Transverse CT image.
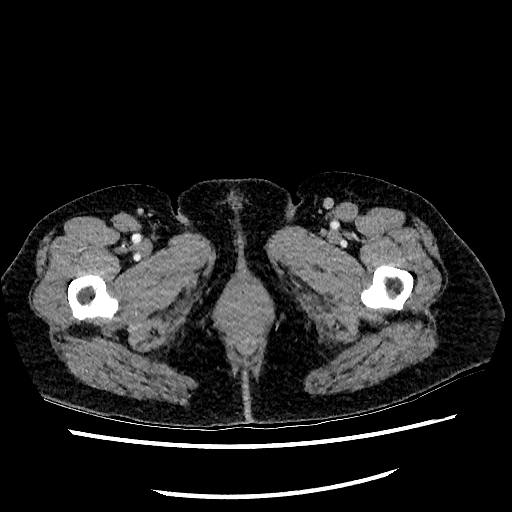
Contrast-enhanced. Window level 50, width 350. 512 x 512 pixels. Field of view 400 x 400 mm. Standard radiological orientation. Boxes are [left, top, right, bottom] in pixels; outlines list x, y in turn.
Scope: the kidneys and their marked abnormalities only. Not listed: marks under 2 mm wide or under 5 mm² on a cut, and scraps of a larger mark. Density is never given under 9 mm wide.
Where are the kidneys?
No kidney is on this slice, which lies about 20 cm below the level of the kidneys.
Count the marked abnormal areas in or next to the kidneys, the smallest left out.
None.